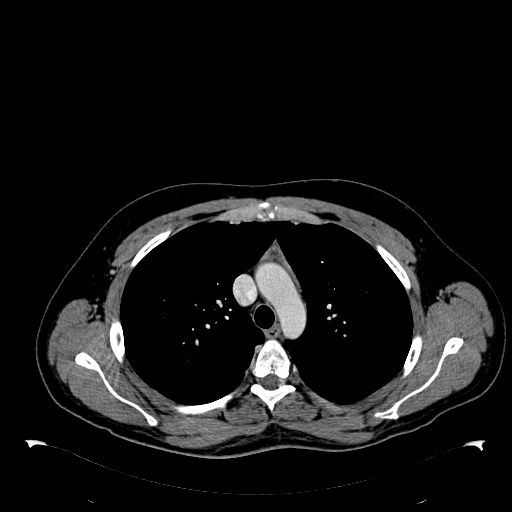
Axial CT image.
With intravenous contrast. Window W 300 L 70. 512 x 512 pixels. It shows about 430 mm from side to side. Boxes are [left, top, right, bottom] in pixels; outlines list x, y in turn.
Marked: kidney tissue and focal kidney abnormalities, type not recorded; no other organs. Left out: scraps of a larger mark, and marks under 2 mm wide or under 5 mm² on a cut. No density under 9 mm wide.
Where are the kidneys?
The slice lies above the level of the kidneys, by about 20 cm; no kidney tissue is cut.
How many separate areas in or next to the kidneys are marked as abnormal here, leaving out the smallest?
None.